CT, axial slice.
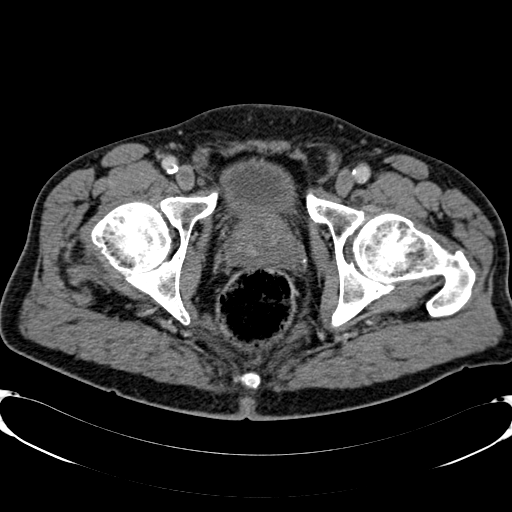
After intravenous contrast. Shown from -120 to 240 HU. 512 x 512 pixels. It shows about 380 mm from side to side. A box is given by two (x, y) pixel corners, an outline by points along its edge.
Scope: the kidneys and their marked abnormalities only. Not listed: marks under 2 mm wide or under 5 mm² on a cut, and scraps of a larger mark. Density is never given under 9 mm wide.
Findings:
The slice lies below the level of the kidneys, by about 17 cm; no kidney tissue is cut.